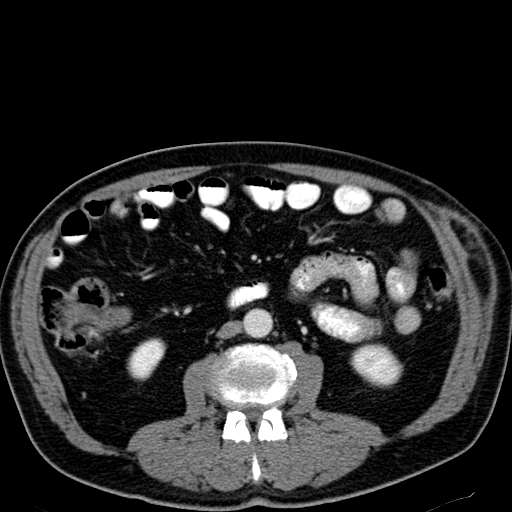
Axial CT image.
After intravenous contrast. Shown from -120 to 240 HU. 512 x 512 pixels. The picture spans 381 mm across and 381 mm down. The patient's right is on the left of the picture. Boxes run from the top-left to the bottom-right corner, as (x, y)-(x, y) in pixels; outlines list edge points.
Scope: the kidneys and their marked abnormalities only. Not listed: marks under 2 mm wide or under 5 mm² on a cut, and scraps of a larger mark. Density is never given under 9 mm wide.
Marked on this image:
Right kidney tissue: outline (151, 339) (161, 339) (164, 341) (165, 352) (163, 359) (159, 362) (159, 364) (157, 365) (152, 375) (149, 378) (144, 380) (136, 379) (130, 374) (129, 371) (130, 356) (136, 350) (138, 345) (146, 340), at the level of its lower pole. Left kidney tissue: outline (370, 344) (384, 345) (385, 347) (390, 349) (394, 353) (396, 358) (400, 361) (400, 363) (403, 366) (403, 371) (398, 382) (392, 384) (391, 386) (378, 386) (377, 384) (372, 384) (368, 382) (362, 376) (357, 374) (357, 372) (352, 366) (352, 355) (357, 349) (363, 347) (364, 345), cut through its lower pole.
No abnormality is recorded in either kidney on this cut.